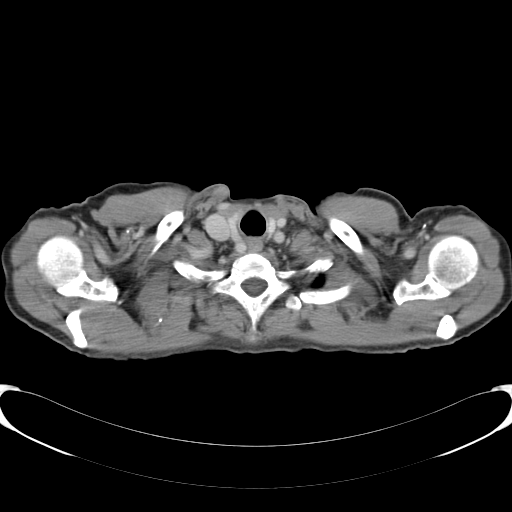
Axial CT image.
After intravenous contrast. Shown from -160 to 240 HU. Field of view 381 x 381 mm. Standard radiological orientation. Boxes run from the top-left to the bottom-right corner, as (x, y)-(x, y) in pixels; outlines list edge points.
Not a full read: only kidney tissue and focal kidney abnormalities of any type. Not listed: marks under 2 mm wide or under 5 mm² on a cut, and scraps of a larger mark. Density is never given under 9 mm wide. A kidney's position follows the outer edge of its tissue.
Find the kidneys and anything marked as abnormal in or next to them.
No kidney is on this slice, which lies roughly 24 cm above the level of the kidneys.